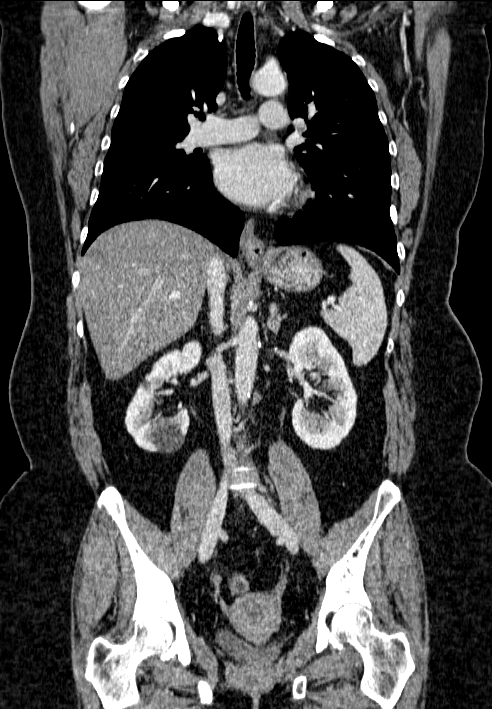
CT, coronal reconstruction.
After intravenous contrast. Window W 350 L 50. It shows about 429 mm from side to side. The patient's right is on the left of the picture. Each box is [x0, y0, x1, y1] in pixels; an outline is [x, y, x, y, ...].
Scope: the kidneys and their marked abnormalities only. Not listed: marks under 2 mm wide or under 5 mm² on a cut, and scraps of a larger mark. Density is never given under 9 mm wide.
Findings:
Right kidney tissue: in two parts, outline [188, 343, 198, 343, 200, 348, 198, 363, 188, 372, 178, 372, 174, 374, 167, 381, 165, 381, 164, 384, 162, 384, 159, 388, 158, 393, 154, 397, 150, 417, 151, 420, 156, 420, 152, 424, 154, 426, 154, 430, 152, 432, 151, 438, 156, 451, 148, 451, 146, 449, 143, 449, 139, 446, 130, 434, 126, 425, 126, 417, 130, 402, 133, 400, 139, 387, 142, 387, 145, 391, 147, 391, 151, 388, 151, 384, 148, 381, 146, 381, 145, 377, 151, 372, 158, 360, 167, 353, 172, 353, 176, 350, 181, 351, 184, 346, 186, 346] and outline [180, 410, 187, 410, 189, 417, 189, 427, 185, 437, 182, 436, 182, 430, 178, 424, 175, 424, 173, 422, 160, 422, 162, 418, 171, 418, 173, 417]. The left renal parenchyma is at [287, 325, 359, 451].
| Finding and side | Description | Size on this cut | Attenuation | Position |
|---|---|---|---|---|
| focal lesion, right kidney | mid portion | 9 x 9 mm | - | [140, 380, 152, 392] |
| focal lesion, right kidney | medial lower pole | 33 x 30 mm | average density 10 HU, lower than the kidney tissue beside it (about 120 HU) | [150, 421, 186, 454] |
The left kidney shows no marked focal lesion here.